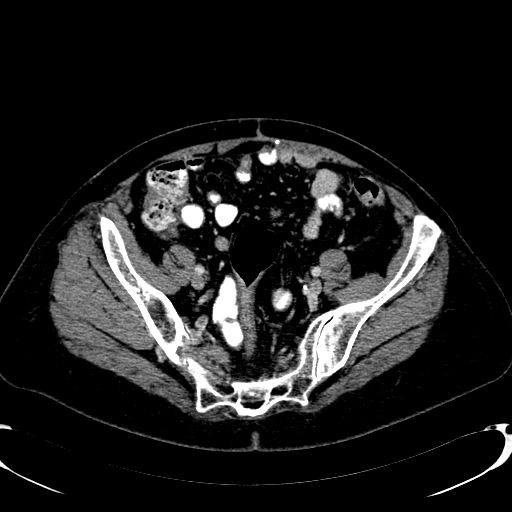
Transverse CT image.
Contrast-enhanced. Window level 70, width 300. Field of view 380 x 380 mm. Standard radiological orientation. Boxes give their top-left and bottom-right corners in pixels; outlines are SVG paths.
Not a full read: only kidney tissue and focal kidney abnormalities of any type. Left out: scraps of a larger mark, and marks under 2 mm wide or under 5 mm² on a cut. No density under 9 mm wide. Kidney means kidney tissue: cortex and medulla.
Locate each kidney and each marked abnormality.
The slice lies below the level of the kidneys, by about 9 cm; no kidney tissue is cut.